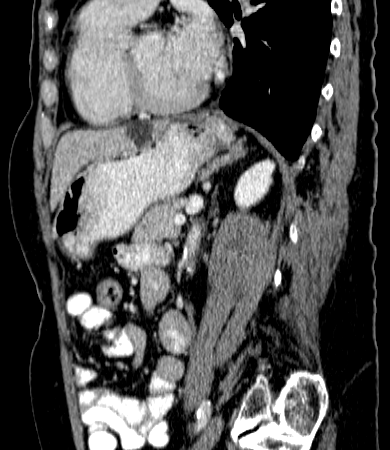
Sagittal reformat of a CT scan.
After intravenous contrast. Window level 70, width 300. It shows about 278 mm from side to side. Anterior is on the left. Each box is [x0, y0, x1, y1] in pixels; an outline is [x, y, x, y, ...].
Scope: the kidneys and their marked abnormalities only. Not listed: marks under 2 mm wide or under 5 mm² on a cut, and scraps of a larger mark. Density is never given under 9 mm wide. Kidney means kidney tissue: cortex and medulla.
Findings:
Left kidney [232, 157, 278, 213].
The left kidney shows no marked abnormality here.